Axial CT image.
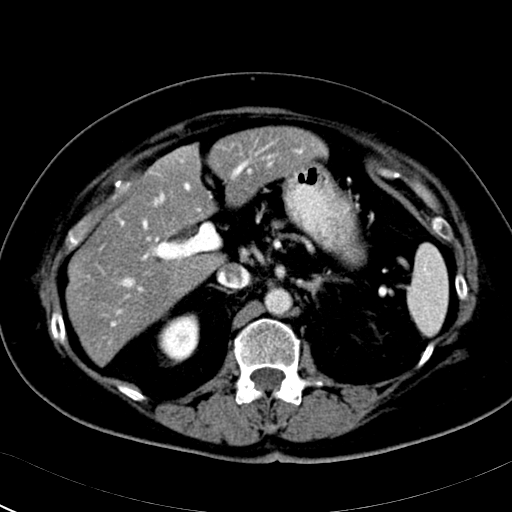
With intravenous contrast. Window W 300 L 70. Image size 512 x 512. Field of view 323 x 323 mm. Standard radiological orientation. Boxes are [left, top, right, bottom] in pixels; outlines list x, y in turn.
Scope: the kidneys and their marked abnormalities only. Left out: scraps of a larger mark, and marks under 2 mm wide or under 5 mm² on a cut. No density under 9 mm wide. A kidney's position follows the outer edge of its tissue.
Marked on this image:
Right kidney tissue: outline [178, 318, 194, 319, 197, 324, 196, 346, 194, 350, 183, 360, 170, 358, 162, 346, 163, 333, 169, 325], at the level of its upper third. This cut lies at the very end of the left kidney.
No focal abnormality is marked in the right kidney on this image.